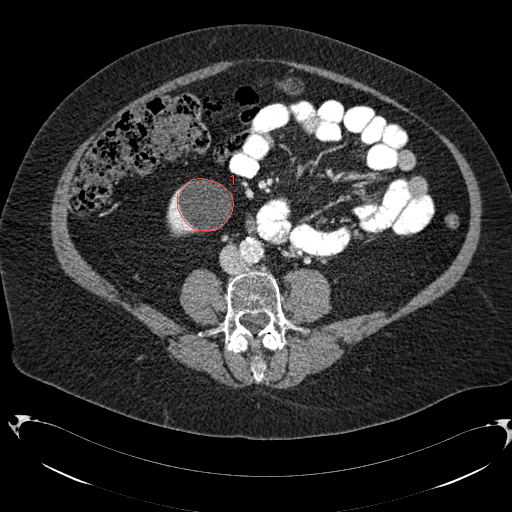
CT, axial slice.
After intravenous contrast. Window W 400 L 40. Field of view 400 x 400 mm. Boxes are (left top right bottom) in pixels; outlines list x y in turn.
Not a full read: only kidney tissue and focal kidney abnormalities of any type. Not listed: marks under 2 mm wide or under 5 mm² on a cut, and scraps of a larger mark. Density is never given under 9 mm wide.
Right kidney tissue: outline (182 187 184 187 183 191 179 195 179 208 186 221 197 229 196 231 191 231 183 235 177 235 173 232 170 227 170 205 172 198 176 191). No left kidney on this image.
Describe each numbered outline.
1. 4.2 x 3.8 cm focal lesion of the right kidney, medial part, about 5 HU inside, close to water in density.